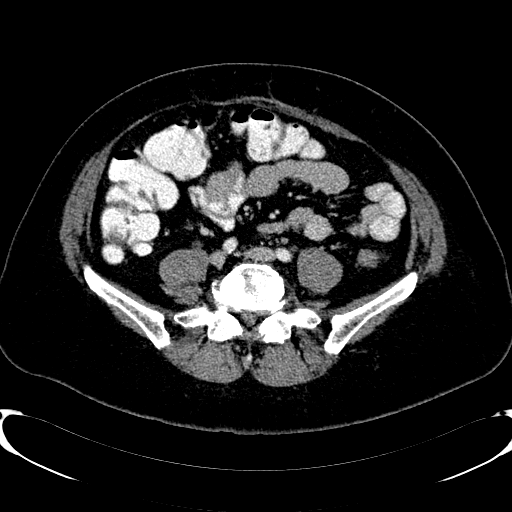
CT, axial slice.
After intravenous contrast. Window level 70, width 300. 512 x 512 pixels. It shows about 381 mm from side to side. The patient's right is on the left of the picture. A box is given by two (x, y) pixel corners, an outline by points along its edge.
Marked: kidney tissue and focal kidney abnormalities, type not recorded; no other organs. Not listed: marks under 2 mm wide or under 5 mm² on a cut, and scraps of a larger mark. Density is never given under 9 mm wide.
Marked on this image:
This slice is roughly 4 cm below the level of the kidneys and shows no kidney.